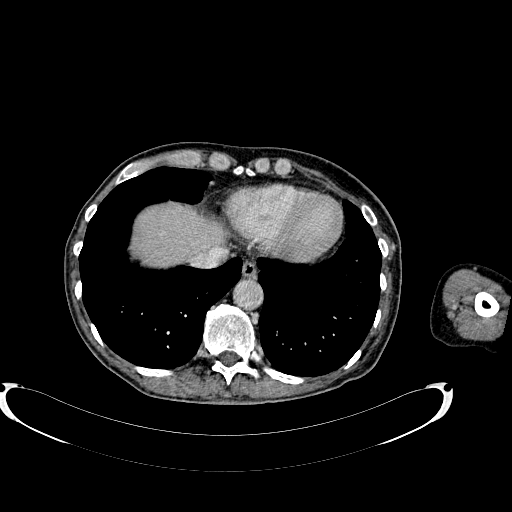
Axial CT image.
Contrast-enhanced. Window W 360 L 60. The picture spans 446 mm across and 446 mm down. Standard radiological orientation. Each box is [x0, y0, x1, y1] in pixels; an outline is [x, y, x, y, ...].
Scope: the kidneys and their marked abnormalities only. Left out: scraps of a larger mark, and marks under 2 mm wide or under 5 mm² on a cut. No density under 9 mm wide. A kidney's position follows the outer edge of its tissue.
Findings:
The slice lies above the level of the kidneys, by about 5 cm; no kidney tissue is cut.